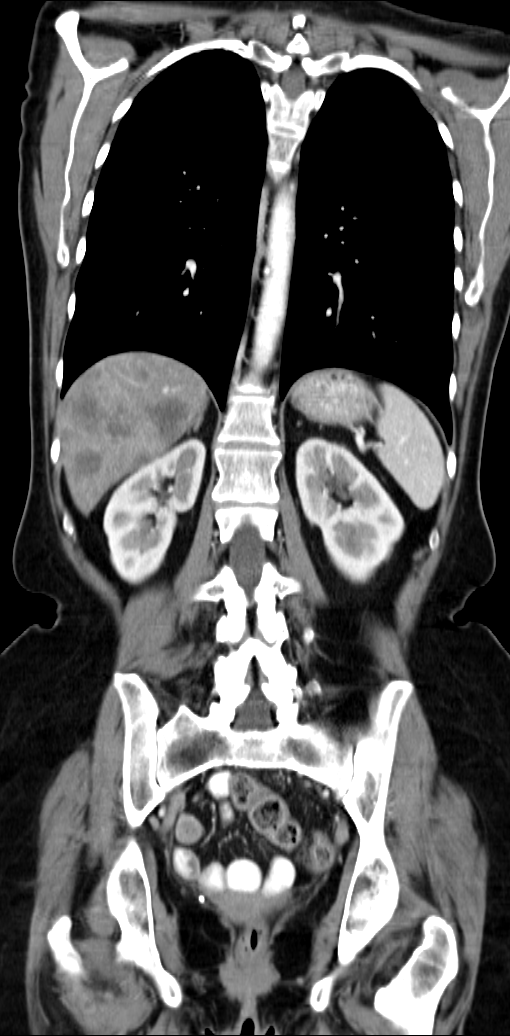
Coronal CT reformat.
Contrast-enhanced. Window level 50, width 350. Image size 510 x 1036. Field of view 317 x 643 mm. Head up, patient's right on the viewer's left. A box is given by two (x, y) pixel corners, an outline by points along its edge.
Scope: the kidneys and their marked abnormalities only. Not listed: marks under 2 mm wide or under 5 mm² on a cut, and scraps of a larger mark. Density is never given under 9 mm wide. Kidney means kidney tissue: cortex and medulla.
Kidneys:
Right kidney tissue: outline (192, 439) (199, 440) (206, 449) (206, 459) (204, 470) (201, 477) (199, 494) (193, 505) (188, 510) (176, 514) (176, 524) (172, 535) (171, 543) (168, 546) (166, 553) (157, 569) (150, 575) (138, 581) (130, 581) (124, 579) (116, 570) (115, 564) (112, 560) (111, 550) (108, 543) (108, 536) (104, 528) (104, 515) (107, 505) (112, 499) (113, 493) (131, 475) (149, 465) (155, 460) (170, 453) (173, 448). Left kidney tissue: outline (311, 438) (326, 440) (329, 444) (341, 447) (357, 459) (379, 482) (399, 511) (404, 522) (400, 537) (392, 545) (386, 558) (373, 572) (363, 580) (353, 579) (336, 564) (326, 548) (322, 529) (319, 526) (312, 524) (310, 522) (303, 509) (302, 501) (299, 495) (296, 476) (297, 453) (301, 445) (306, 440).
| Finding | Site and notes | Size | Density | Location |
|---|---|---|---|---|
| focal lesion, left kidney | only its edge is cut here | - | - | (341, 543)-(361, 556) |
The right kidney shows no marked focal lesion here.